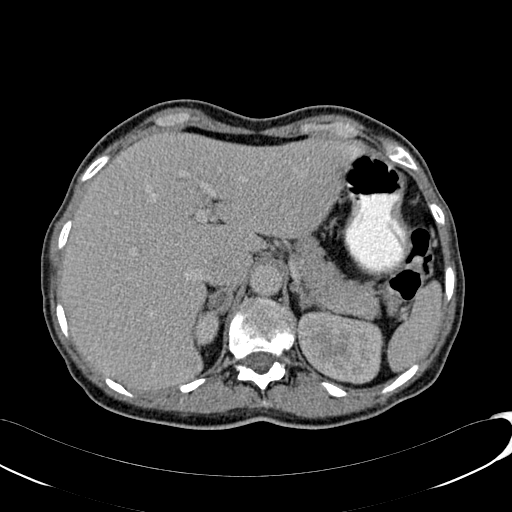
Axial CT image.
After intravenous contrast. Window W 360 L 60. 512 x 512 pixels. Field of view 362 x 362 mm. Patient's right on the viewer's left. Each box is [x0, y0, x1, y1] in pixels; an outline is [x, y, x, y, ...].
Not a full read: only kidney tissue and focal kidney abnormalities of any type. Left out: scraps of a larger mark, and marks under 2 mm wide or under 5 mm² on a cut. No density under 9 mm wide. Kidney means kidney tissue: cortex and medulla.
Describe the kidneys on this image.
Right kidney tissue: outline [207, 313, 212, 313, 217, 316, 218, 318, 218, 329, 214, 336, 214, 338, 212, 339, 212, 341, 207, 342, 206, 344, 199, 344, 197, 337, 197, 327, 199, 321, 201, 320, 201, 318], at the level of its upper pole. Left kidney tissue: outline [312, 312, 320, 312, 322, 314, 339, 316, 344, 319, 363, 321, 371, 323, 377, 327, 381, 333, 383, 345, 381, 348, 380, 367, 374, 377, 365, 384, 354, 384, 352, 382, 343, 382, 336, 379, 332, 379, 314, 368, 313, 365, 308, 361, 303, 350, 301, 350, 301, 346, 298, 341, 298, 322, 302, 316, 310, 314]; the slice crosses its upper pole.
No focal abnormality is recorded in either kidney on this cut.